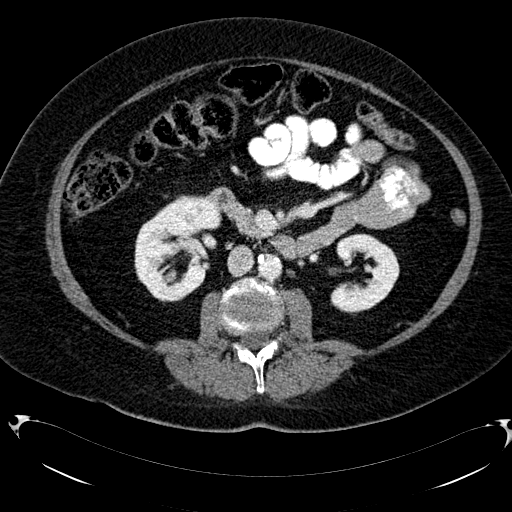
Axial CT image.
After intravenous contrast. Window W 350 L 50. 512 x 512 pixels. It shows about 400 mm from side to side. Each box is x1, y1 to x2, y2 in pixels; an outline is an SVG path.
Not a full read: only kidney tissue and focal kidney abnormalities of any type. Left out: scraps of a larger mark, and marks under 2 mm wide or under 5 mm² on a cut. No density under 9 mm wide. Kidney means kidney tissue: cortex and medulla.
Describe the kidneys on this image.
Right kidney tissue: x1=134 y1=196 x2=221 y2=303. Left kidney tissue: x1=330 y1=232 x2=401 y2=314.
No focal abnormality is marked in either kidney on this image.